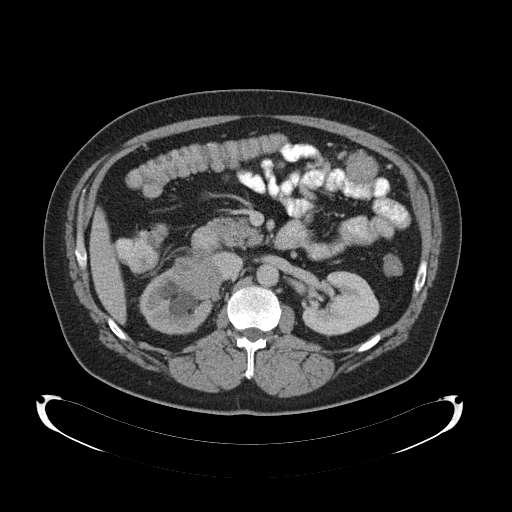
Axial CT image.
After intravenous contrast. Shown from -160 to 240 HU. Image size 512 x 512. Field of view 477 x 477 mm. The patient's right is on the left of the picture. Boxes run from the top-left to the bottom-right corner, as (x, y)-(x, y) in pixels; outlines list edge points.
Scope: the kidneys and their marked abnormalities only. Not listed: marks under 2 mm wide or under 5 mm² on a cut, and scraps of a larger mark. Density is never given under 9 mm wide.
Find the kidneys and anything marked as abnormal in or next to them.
Right kidney tissue: in two parts, outline (176, 260) (179, 261) (176, 268) (180, 269) (185, 278) (183, 280) (183, 285) (181, 287) (172, 283) (168, 286) (164, 293) (165, 295) (170, 299) (170, 308) (175, 314) (185, 315) (204, 302) (204, 298) (212, 297) (214, 295) (214, 291) (218, 289) (219, 295) (216, 300) (213, 300) (211, 302) (211, 310) (206, 319) (199, 326) (190, 332) (169, 333) (156, 328) (150, 322) (148, 323) (144, 312) (140, 308) (140, 303) (141, 297) (149, 283) (153, 279) (170, 269) and outline (207, 257) (212, 257) (215, 265) (221, 270) (222, 272) (222, 283) (220, 284) (217, 280) (219, 277) (216, 274) (217, 272) (206, 265) (204, 261), at the level of its interpolar region. Left kidney tissue: outline (334, 272) (350, 272) (351, 274) (355, 274) (364, 278) (367, 284) (372, 289) (378, 301) (379, 314) (371, 323) (359, 326) (349, 332) (342, 334) (321, 334) (311, 329) (305, 323) (303, 319) (303, 311) (305, 308) (328, 307) (333, 301) (333, 299) (337, 298) (340, 295) (341, 292) (337, 288) (330, 286) (326, 281) (327, 276), cut through its interpolar region.
| Finding | Site and notes | Size | Density | Location |
|---|---|---|---|---|
| lesion, right kidney | anteromedial part | 49 x 35 mm | mean about 60 HU, similar to the adjacent parenchyma (60 HU) | outline (183, 255) (200, 256) (197, 258) (203, 260) (211, 268) (213, 268) (213, 270) (217, 271) (215, 273) (219, 277) (216, 279) (220, 284) (219, 289) (214, 292) (213, 297) (203, 298) (197, 296) (192, 292) (182, 289) (183, 281) (185, 280) (183, 280) (185, 277) (181, 271) (179, 269) (176, 269) (178, 267) (178, 262) (182, 258) (178, 256) |
No lesion is recorded in the left kidney on this cut.